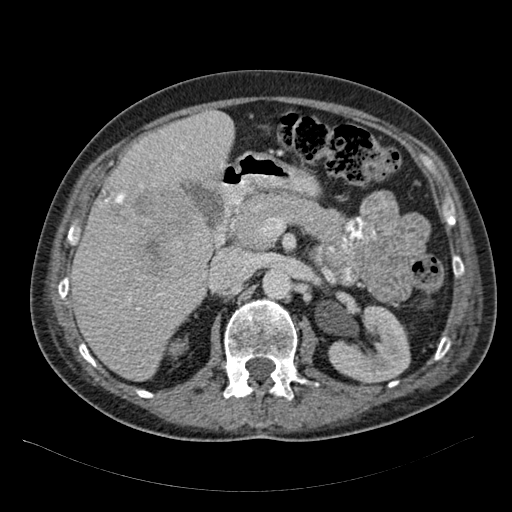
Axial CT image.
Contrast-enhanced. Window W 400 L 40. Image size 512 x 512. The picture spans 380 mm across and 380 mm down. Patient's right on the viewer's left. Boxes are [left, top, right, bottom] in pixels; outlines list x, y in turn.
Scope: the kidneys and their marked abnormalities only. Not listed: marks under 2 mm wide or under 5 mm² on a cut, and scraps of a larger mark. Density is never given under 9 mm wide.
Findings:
Right kidney [169, 339, 183, 359]. The left renal parenchyma is at [327, 304, 413, 384], cut through its interpolar region.
No abnormality is recorded in either kidney on this cut.